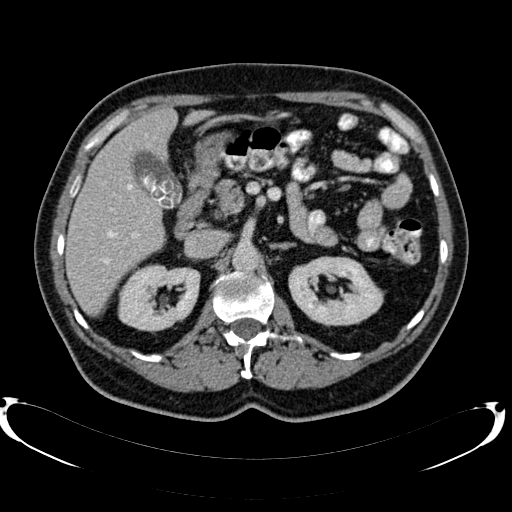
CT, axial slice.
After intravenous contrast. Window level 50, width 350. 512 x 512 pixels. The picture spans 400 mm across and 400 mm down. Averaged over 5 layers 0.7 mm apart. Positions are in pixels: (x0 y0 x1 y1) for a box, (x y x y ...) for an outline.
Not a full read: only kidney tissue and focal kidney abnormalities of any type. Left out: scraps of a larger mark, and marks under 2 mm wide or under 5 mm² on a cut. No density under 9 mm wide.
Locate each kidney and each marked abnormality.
Right kidney (117 263 202 333). Left kidney (286 255 384 328), cut through its interpolar region.
No abnormality is recorded in either kidney on this cut.